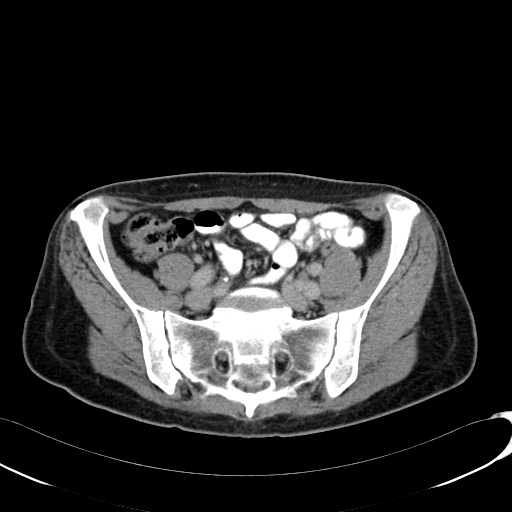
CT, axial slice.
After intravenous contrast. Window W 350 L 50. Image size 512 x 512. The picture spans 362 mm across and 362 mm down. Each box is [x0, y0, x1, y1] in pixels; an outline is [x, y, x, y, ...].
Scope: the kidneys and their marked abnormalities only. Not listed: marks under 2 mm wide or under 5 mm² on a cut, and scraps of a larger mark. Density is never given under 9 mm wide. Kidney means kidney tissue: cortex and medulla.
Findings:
The slice lies below the level of the kidneys, by about 9 cm; no kidney tissue is cut.